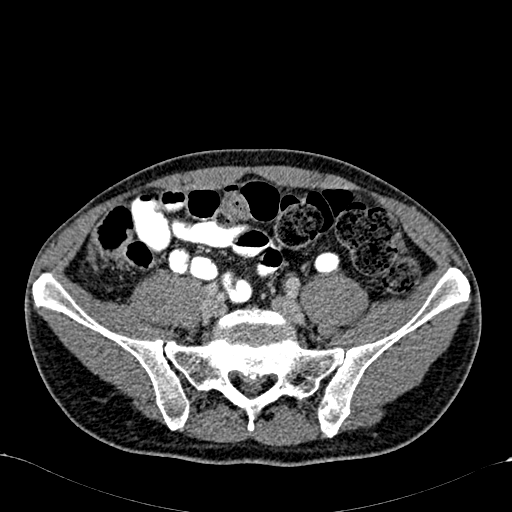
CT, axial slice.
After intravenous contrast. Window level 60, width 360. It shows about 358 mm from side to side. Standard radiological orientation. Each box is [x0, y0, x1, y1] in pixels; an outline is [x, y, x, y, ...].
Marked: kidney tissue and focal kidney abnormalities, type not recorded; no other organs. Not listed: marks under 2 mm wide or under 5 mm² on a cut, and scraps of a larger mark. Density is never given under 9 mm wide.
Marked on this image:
No kidney is on this slice, which lies about 6 cm below the level of the kidney.